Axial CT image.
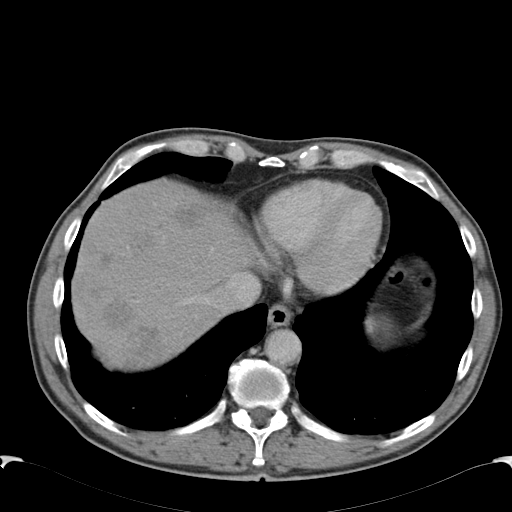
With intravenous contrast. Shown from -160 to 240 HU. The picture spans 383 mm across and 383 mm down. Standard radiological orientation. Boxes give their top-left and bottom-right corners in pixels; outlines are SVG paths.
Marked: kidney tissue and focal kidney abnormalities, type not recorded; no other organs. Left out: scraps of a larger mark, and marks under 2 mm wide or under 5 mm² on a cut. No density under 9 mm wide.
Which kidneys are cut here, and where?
The slice lies above the level of the kidneys, by about 4 cm; no kidney tissue is cut.
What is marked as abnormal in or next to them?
None.